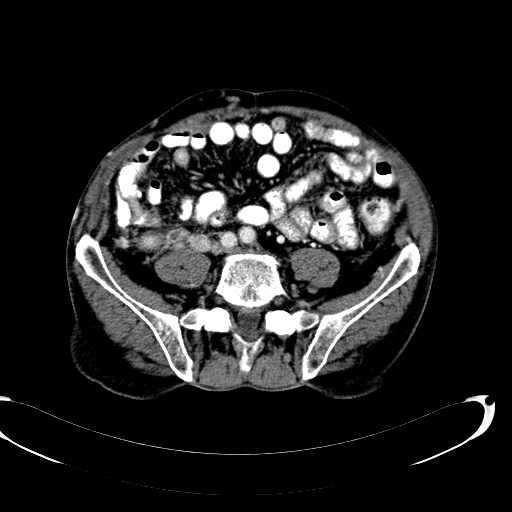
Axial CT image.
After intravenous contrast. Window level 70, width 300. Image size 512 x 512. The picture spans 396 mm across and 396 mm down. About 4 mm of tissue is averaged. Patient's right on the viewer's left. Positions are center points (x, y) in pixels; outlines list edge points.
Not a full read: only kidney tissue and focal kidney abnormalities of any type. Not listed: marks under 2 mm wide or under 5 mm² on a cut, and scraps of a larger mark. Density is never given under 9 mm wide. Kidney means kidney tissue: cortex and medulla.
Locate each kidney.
The slice lies below the level of the kidney, by roughly 4 cm; no kidney tissue is cut.
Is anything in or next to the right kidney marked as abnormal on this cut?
No.
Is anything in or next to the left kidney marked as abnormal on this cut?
No.